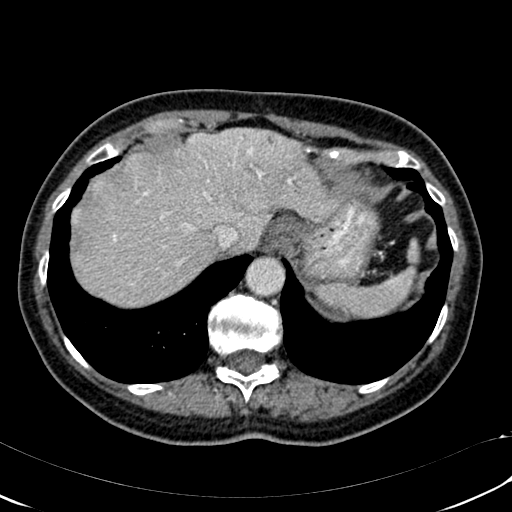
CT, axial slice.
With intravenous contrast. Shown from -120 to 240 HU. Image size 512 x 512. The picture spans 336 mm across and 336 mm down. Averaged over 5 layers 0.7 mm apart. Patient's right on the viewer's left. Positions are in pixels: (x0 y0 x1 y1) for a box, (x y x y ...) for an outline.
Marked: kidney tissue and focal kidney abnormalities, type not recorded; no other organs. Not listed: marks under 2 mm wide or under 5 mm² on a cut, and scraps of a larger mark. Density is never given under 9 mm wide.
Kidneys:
No kidney is on this slice, which lies roughly 3 cm above the level of the kidneys.